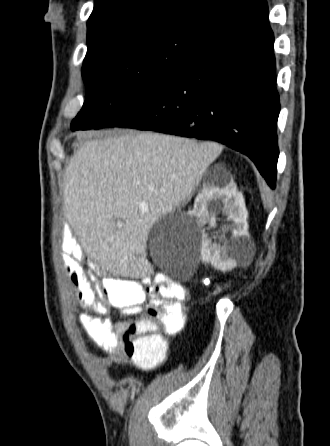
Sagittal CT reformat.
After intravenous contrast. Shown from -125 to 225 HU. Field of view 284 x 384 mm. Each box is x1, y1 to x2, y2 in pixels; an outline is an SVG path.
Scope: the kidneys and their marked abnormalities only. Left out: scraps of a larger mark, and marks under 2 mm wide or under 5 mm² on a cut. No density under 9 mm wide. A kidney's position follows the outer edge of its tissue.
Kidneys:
Right kidney tissue: outline M230 175L236 179L238 188L243 192L245 206L248 210V229L252 236L248 237L246 235H244L242 237H231V233L235 228L231 226V222L228 217L225 214H223L225 210V203L223 200L225 196L223 194L214 195L212 197V200L206 204L205 206L211 211L216 212L218 214V218L215 225L211 228H207L206 225L204 226L205 232L213 237V242L215 244H218L220 246L226 244L225 249L228 258L233 259L238 266L230 272H220L211 266H206V263H203L201 265L198 264V259L202 248L203 237L198 227V224L195 221L196 218L191 214H188L187 209H190L193 206L196 201L198 192L202 191L200 190L202 181L208 186L222 188L228 185L231 178Z.
The right kidney has an abnormality of 63 x 47 mm, anterior part, outline M178 209H183L187 211L189 214L196 216L195 220L197 221L201 230L203 239L198 265L192 276V279L184 280L182 282H174L164 275L158 268L153 257L151 256L148 249V235L152 226L159 216H164Z; about 15 HU inside, close to water in density.
The right kidney has an abnormality of 25 x 23 mm, at x1=202 y1=161 x2=232 y2=189; mean about 5 HU, close to water in density.
Abnormality of the right kidney, 19 x 17 mm, at x1=204 y1=193 x2=227 y2=215; attenuation near 15 HU, lower than the kidney tissue beside it (about 100 HU).
Abnormality of the right kidney, posterior part, 29 x 27 mm, at x1=223 y1=234 x2=257 y2=269; average density 10 HU, close to water in density.
Right renal abnormality, posterior part, at x1=226 y1=198 x2=237 y2=203.